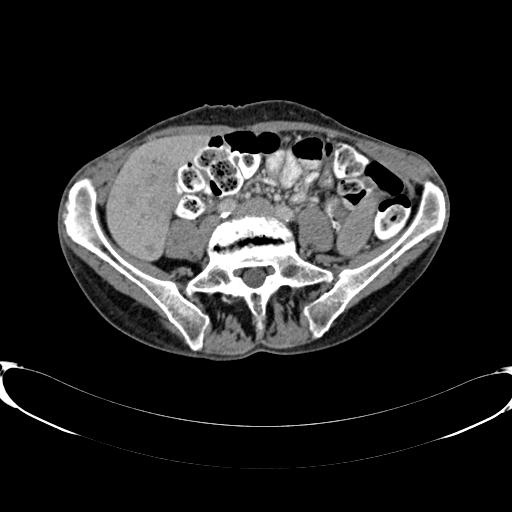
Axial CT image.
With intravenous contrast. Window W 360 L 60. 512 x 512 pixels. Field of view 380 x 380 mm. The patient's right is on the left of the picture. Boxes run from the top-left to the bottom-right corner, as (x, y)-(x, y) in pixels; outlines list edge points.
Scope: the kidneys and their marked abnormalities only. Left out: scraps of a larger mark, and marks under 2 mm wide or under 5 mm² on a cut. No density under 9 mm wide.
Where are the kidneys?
No kidney is on this slice, which lies about 3 cm below the level of the kidneys.
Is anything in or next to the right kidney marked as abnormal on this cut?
No.
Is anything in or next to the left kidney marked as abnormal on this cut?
No.